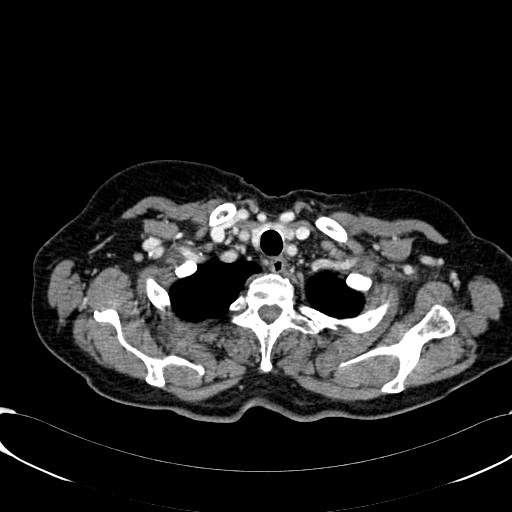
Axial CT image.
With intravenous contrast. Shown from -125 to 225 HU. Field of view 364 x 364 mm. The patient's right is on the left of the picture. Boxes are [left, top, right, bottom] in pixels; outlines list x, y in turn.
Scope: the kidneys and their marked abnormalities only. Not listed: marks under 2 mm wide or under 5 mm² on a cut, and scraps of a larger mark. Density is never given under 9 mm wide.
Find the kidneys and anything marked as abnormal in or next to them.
The slice lies above the level of the kidneys, by about 27 cm; no kidney tissue is cut.